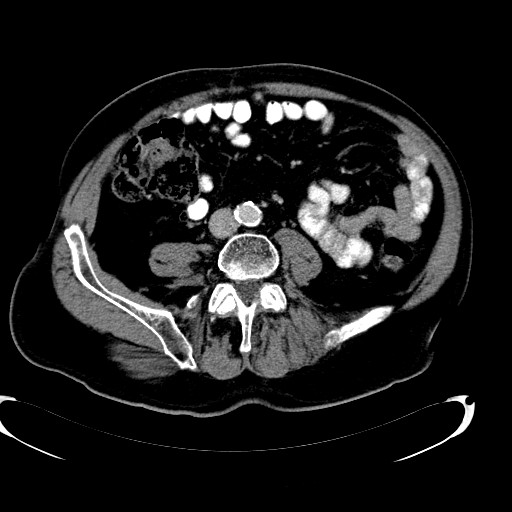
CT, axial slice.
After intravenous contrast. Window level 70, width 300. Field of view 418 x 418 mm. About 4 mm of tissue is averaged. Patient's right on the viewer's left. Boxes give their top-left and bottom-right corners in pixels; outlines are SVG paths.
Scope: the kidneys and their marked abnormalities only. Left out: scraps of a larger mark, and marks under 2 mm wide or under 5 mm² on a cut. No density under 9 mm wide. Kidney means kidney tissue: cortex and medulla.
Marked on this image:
This slice is roughly 3 cm below the level of the kidneys and shows no kidney.